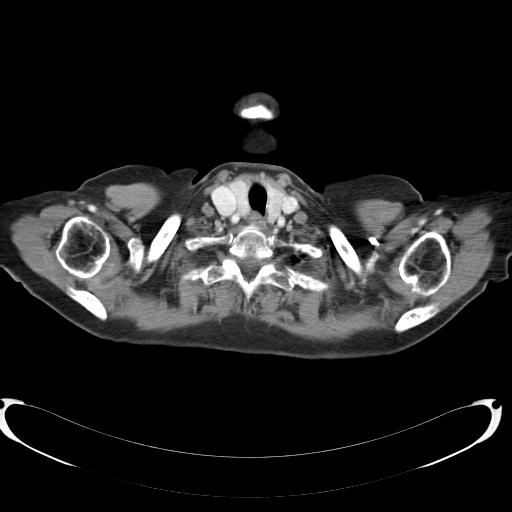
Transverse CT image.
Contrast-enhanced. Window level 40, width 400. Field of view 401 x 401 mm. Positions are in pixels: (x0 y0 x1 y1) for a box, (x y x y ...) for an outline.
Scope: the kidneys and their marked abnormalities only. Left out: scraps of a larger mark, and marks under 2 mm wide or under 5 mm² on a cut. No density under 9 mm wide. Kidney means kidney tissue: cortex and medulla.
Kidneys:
This slice is about 23 cm above the level of the kidneys and shows no kidney.